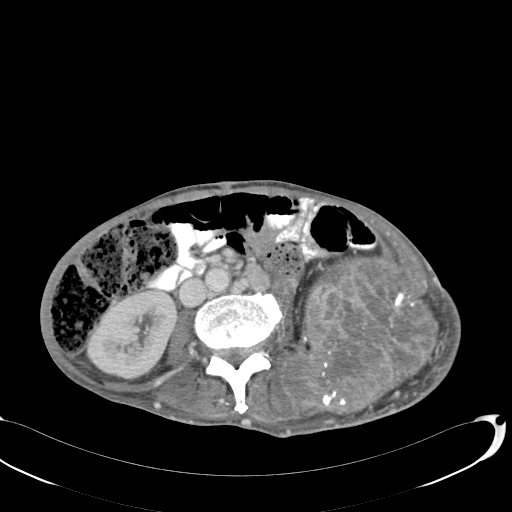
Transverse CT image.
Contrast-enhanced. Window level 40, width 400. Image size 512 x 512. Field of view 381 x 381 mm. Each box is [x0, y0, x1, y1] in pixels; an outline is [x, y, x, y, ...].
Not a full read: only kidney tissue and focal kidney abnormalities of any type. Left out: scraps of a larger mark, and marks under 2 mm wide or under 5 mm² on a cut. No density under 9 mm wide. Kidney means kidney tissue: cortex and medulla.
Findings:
Right kidney [86, 288, 179, 379]. The left kidney is absent.
No focal abnormality is marked in the right kidney on this image.